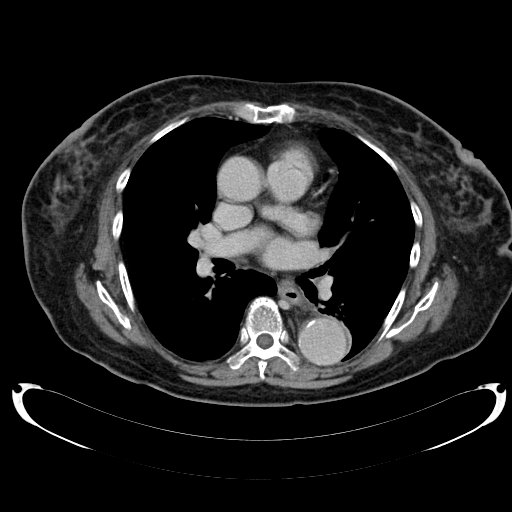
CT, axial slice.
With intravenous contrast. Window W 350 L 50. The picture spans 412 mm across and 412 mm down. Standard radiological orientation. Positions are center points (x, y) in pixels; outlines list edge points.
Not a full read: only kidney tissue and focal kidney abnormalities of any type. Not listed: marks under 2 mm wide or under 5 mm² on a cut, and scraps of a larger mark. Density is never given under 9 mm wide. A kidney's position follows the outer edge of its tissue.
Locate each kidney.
This slice is about 13 cm above the level of the kidneys and shows no kidney.
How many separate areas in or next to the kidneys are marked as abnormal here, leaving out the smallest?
None.